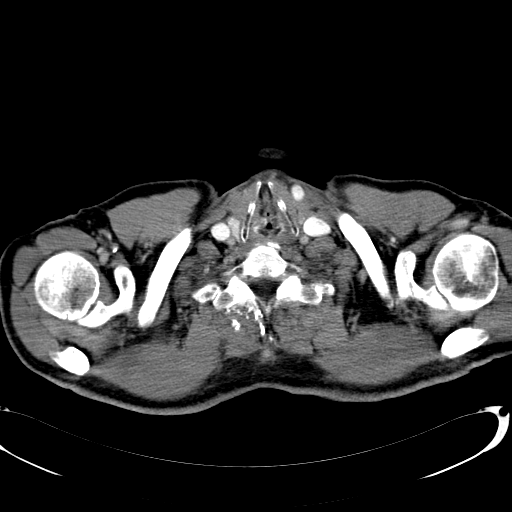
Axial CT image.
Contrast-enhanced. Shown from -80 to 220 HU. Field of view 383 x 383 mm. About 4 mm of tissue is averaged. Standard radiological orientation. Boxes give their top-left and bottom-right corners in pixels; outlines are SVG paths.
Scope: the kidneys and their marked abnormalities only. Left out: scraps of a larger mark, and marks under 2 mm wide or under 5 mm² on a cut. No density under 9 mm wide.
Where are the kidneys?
No kidney is on this slice, which lies roughly 31 cm above the level of the kidneys.
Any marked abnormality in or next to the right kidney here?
No.
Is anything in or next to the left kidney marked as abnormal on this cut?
No.